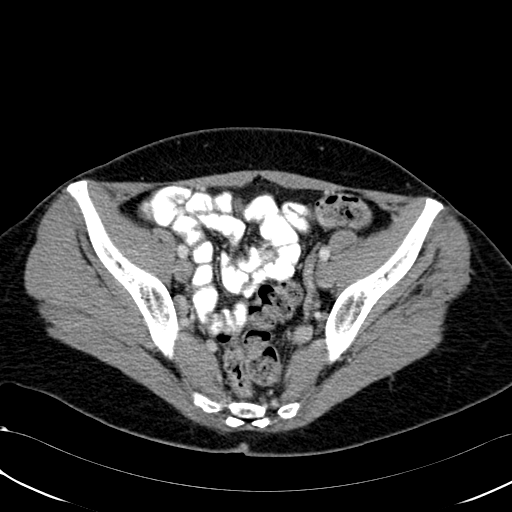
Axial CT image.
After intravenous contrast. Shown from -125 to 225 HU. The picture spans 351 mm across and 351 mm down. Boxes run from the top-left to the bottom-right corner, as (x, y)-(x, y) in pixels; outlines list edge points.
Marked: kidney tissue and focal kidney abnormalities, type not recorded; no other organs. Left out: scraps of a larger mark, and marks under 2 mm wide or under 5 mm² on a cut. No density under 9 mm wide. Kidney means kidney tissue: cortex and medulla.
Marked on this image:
The slice lies below the level of the kidneys, by roughly 11 cm; no kidney tissue is cut.